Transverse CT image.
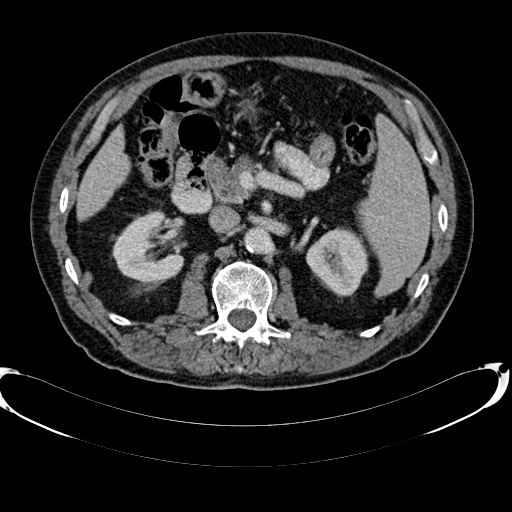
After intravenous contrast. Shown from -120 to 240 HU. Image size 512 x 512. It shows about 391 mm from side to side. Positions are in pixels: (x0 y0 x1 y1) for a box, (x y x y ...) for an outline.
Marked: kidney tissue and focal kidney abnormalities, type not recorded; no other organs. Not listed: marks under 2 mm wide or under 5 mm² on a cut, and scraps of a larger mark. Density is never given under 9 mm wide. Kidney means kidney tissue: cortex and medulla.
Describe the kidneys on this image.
Right kidney (111 210 185 286), at the level of its middle third. The left renal parenchyma is at (304 227 369 298); the slice crosses its upper third.
No focal abnormality is marked in either kidney on this image.